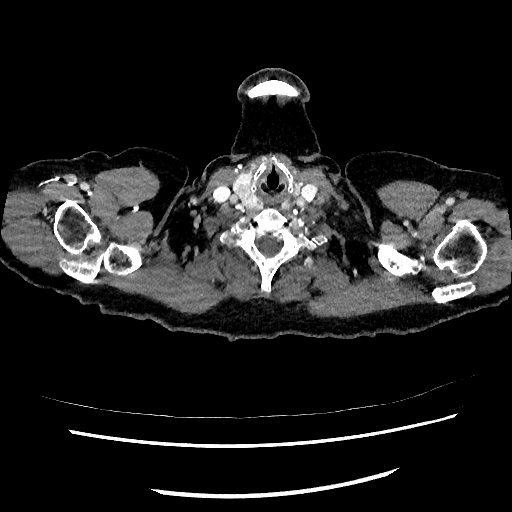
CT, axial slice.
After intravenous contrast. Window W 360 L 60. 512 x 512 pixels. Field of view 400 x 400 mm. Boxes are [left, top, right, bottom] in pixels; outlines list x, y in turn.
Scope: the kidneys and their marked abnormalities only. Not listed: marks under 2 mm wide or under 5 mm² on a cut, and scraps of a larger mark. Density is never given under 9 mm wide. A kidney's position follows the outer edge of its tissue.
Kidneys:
No kidney is on this slice, which lies roughly 26 cm above the level of the kidneys.